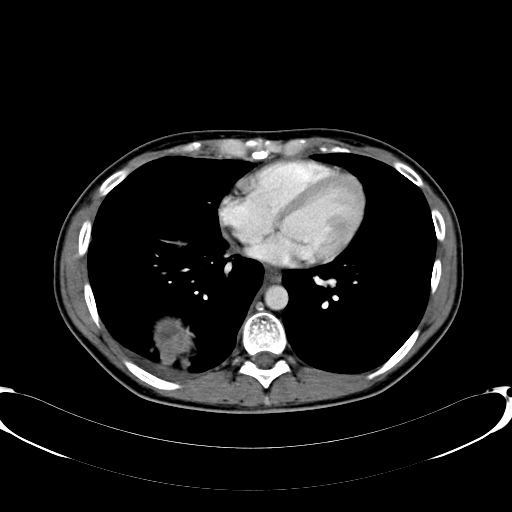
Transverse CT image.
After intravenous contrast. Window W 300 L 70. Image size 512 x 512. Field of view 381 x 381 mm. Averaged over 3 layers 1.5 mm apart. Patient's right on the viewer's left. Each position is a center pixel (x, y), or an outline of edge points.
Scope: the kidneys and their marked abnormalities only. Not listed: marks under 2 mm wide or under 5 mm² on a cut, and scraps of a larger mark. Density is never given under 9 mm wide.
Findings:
No kidney is on this slice, which lies roughly 8 cm above the level of the kidneys.